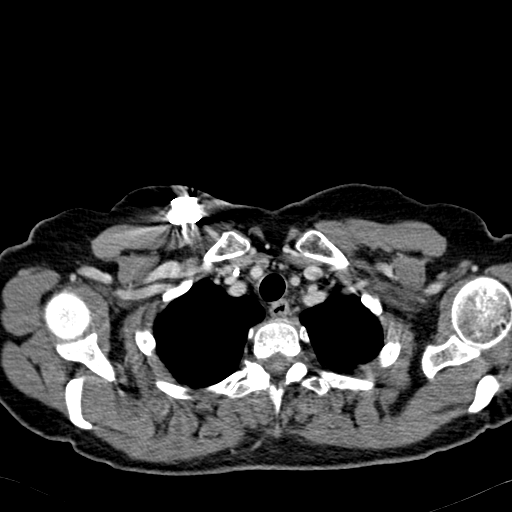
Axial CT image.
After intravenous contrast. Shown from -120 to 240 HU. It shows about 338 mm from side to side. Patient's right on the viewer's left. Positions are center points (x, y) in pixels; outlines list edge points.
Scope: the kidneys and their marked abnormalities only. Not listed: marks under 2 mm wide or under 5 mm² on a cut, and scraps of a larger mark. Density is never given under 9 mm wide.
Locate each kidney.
This slice is about 21 cm above the level of the kidneys and shows no kidney.
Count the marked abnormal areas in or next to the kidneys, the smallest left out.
None.